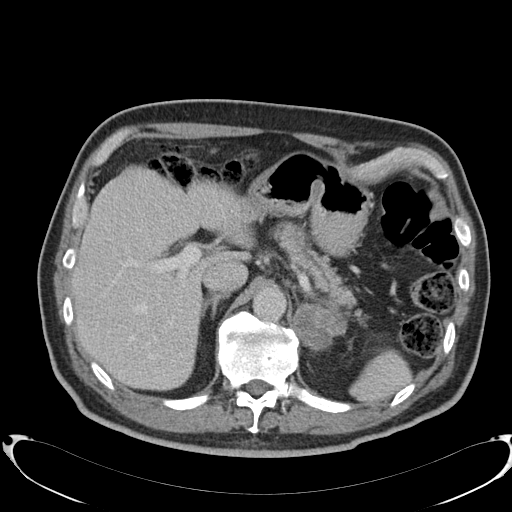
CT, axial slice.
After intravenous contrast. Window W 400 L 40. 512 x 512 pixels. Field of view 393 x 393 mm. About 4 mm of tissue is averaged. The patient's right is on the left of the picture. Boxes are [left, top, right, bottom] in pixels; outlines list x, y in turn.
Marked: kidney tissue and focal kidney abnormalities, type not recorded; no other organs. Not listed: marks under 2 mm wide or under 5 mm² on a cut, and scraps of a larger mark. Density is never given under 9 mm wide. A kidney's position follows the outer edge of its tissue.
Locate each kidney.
No kidney is on this slice, which lies less than 3 cm above the level of the kidneys.
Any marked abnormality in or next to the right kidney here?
No.
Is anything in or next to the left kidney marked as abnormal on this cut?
No.